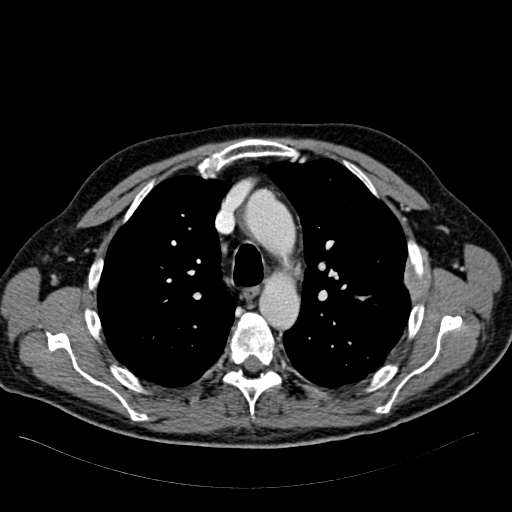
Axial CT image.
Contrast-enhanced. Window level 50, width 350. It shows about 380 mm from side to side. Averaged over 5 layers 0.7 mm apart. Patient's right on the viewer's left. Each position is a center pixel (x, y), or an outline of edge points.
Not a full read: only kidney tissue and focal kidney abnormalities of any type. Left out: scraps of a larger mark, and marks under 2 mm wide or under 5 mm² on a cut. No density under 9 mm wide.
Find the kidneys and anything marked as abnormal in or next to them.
No kidney is on this slice, which lies roughly 19 cm above the level of the kidneys.